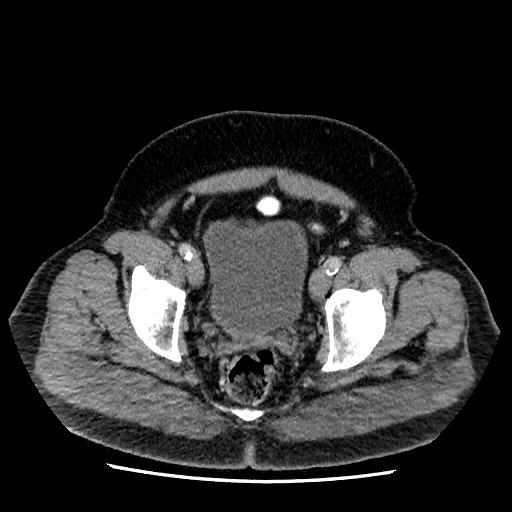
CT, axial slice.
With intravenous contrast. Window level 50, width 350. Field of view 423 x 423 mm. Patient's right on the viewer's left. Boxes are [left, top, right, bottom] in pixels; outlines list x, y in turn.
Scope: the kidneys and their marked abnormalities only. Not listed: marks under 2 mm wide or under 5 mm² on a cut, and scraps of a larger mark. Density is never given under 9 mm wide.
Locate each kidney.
This slice is about 12 cm below the level of the kidneys and shows no kidney.
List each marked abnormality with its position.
None.